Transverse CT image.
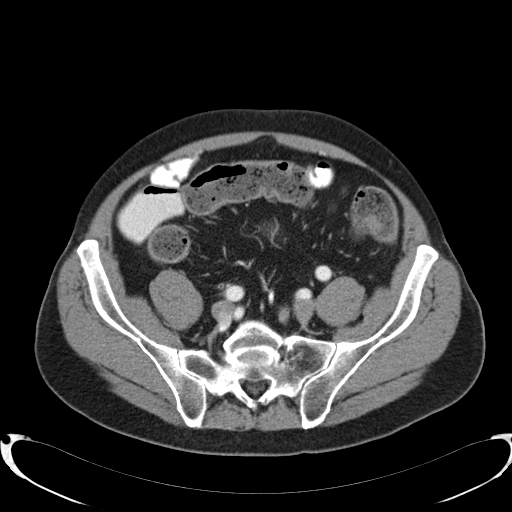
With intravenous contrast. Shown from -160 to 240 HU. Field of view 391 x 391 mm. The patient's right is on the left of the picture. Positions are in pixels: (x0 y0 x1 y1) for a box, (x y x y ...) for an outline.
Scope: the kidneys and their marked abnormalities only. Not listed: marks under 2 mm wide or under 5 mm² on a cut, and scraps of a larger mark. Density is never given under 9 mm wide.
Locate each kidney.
The slice lies below the level of the kidney, by about 7 cm; no kidney tissue is cut.
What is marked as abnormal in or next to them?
None.